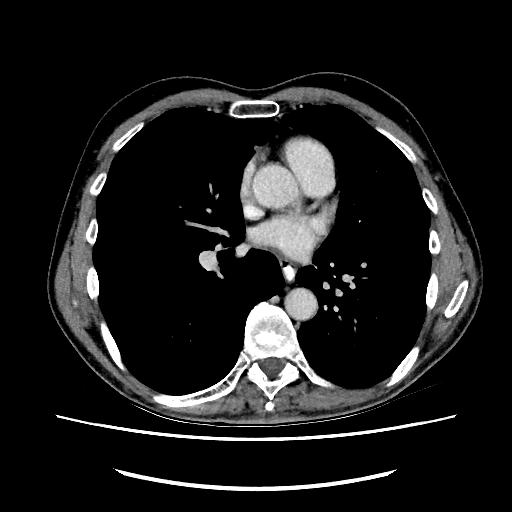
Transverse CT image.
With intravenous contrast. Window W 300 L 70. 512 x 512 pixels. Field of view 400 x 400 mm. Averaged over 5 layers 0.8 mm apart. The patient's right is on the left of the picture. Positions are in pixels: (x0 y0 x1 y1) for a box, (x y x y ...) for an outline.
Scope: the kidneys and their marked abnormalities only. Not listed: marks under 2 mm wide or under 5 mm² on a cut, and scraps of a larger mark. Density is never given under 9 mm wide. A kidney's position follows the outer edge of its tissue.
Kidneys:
No kidney is on this slice, which lies roughly 11 cm above the level of the kidneys.